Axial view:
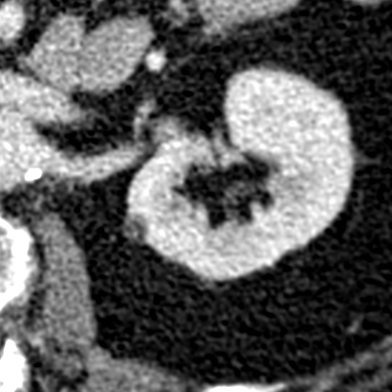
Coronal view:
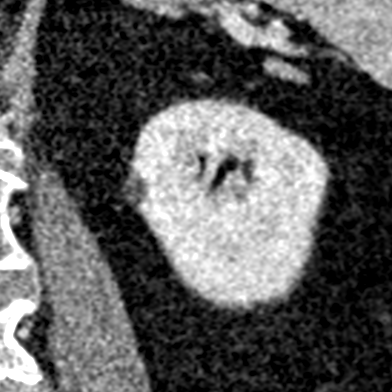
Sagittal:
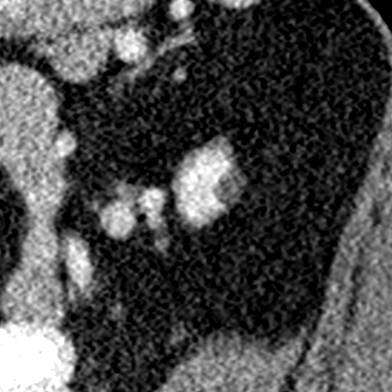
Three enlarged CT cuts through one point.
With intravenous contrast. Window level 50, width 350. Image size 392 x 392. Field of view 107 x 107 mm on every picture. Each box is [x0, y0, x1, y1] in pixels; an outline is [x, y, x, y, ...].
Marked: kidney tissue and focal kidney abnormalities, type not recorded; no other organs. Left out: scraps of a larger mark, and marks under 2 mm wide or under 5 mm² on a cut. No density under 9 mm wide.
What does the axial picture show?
Left kidney tissue: outline [255, 69, 284, 71, 291, 76, 311, 82, 317, 89, 335, 99, 348, 124, 351, 145, 350, 188, 335, 219, 306, 246, 288, 253, 271, 266, 264, 267, 260, 272, 250, 275, 215, 279, 200, 276, 178, 261, 160, 253, 152, 246, 152, 243, 146, 239, 148, 225, 142, 216, 126, 217, 129, 187, 134, 181, 135, 175, 140, 173, 143, 165, 156, 155, 160, 147, 169, 138, 197, 135, 208, 139, 212, 146, 212, 158, 208, 163, 197, 164, 186, 173, 180, 193, 206, 215, 206, 219, 212, 226, 221, 227, 229, 224, 248, 223, 254, 209, 269, 206, 272, 200, 270, 180, 273, 170, 267, 161, 259, 157, 238, 155, 238, 151, 233, 144, 232, 123, 226, 117, 227, 92, 230, 90, 233, 80, 238, 73].
- 8 mm focal abnormality of the left kidney, medial part, at [124, 213, 150, 243].
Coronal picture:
Left kidney tissue: outline [200, 99, 225, 99, 231, 103, 245, 104, 270, 117, 281, 128, 308, 143, 324, 164, 326, 189, 315, 220, 308, 258, 290, 288, 281, 296, 250, 304, 224, 304, 200, 293, 184, 278, 182, 272, 173, 263, 164, 244, 158, 239, 151, 222, 142, 210, 142, 203, 149, 193, 148, 187, 140, 175, 130, 174, 129, 167, 137, 153, 146, 126, 159, 113, 170, 107, 194, 103].
- Focal abnormality of the left kidney, medial part, 8 mm, at [124, 172, 151, 204].
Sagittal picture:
Left kidney tissue: outline [215, 143, 221, 143, 225, 147, 235, 166, 234, 173, 223, 178, 215, 190, 216, 195, 227, 202, 227, 208, 209, 222, 191, 226, 176, 206, 176, 175, 189, 157].
- Focal abnormality of the left kidney, 8 mm, at [212, 171, 243, 204].
Axial [124, 213, 150, 243], coronal [124, 172, 151, 204] and sagittal [212, 171, 243, 204] show the same focal abnormality: left kidney, medial upper pole, 6 x 7 x 8 mm (transverse x AP x craniocaudal).